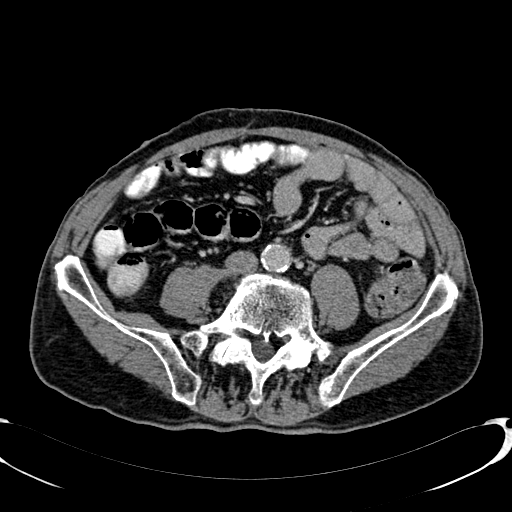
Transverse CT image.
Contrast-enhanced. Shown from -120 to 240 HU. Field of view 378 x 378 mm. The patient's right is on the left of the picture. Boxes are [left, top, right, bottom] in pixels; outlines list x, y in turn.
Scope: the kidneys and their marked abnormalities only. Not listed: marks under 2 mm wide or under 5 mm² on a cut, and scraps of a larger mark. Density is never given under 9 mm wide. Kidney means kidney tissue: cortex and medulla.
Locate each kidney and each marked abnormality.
The slice lies below the level of the kidneys, by less than 3 cm; no kidney tissue is cut.